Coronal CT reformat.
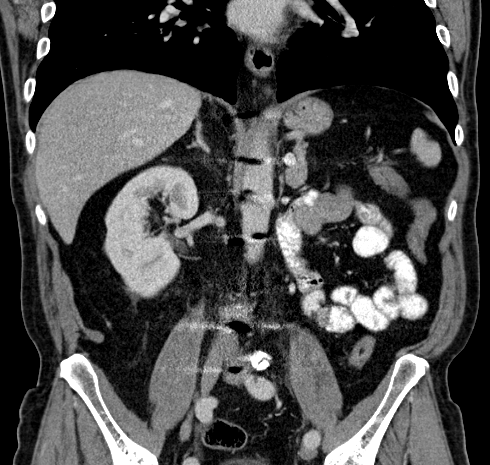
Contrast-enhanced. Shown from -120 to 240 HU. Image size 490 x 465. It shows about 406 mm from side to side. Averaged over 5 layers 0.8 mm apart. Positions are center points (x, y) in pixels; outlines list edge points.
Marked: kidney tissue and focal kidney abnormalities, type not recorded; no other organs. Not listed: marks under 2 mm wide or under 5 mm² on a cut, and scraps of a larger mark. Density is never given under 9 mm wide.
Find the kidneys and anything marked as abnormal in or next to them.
Right kidney tissue: outline (156, 166) (176, 168) (184, 170) (188, 173) (197, 189) (198, 210) (194, 215) (187, 219) (176, 219) (171, 214) (166, 212) (166, 204) (163, 201) (160, 201) (158, 197) (150, 203) (148, 212) (145, 215) (147, 233) (150, 237) (167, 236) (173, 245) (176, 254) (176, 261) (177, 264) (179, 262) (179, 265) (177, 266) (175, 275) (158, 293) (152, 296) (145, 296) (133, 292) (112, 265) (106, 252) (106, 217) (111, 205) (122, 188) (130, 180) (140, 173). The left renal fossa holds no kidney.